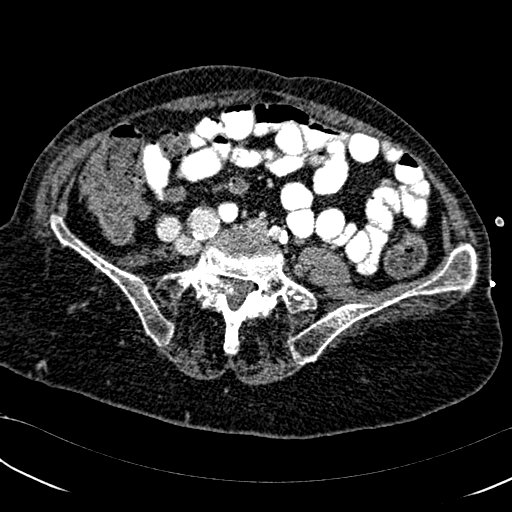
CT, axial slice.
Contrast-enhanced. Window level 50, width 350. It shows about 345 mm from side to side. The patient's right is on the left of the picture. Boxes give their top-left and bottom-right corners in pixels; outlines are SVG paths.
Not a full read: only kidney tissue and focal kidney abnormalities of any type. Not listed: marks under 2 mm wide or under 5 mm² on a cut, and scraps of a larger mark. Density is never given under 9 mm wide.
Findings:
No kidney is on this slice, which lies about 6 cm below the level of the kidney.